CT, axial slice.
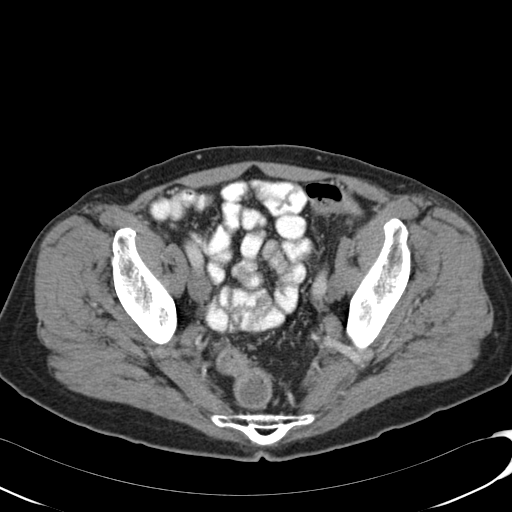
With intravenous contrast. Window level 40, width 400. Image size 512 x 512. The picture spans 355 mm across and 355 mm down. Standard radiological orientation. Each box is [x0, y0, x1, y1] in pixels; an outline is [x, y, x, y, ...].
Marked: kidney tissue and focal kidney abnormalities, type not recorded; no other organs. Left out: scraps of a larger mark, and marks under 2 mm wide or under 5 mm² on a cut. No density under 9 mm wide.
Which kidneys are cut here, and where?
No kidney is on this slice, which lies about 12 cm below the level of the kidneys.
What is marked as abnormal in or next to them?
None.